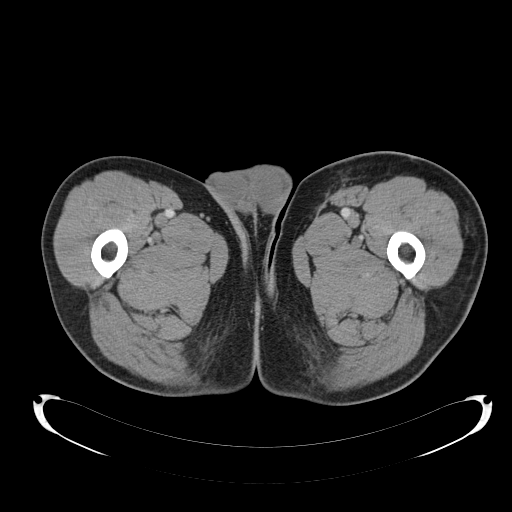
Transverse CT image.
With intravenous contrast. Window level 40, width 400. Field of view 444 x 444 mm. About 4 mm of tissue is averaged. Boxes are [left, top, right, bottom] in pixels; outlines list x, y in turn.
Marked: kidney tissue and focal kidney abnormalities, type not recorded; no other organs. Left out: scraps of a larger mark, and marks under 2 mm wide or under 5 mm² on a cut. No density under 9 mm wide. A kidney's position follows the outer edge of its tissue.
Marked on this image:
No kidney is on this slice, which lies about 27 cm below the level of the kidneys.